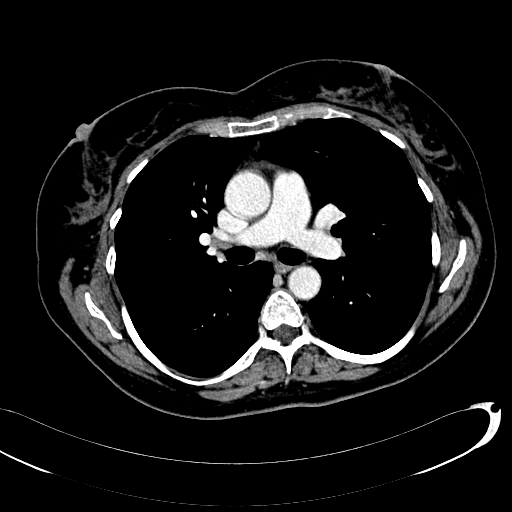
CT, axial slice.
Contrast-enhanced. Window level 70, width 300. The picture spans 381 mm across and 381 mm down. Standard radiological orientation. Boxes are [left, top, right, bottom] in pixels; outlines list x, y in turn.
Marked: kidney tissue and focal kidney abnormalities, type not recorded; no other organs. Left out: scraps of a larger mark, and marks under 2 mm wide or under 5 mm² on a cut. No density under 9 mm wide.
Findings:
This slice is roughly 16 cm above the level of the kidneys and shows no kidney.